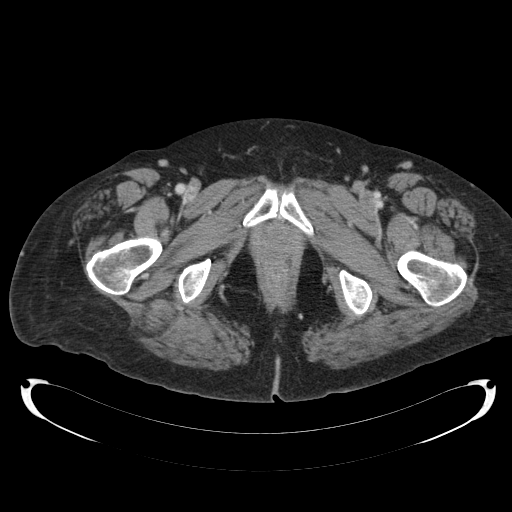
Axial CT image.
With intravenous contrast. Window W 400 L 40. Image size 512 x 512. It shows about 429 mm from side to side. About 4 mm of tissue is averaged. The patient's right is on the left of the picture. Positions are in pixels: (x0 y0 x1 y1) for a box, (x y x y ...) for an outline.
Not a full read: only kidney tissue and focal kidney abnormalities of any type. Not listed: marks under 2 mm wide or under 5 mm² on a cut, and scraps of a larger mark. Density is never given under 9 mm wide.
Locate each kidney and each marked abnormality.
The slice lies below the level of the kidney, by about 20 cm; no kidney tissue is cut.